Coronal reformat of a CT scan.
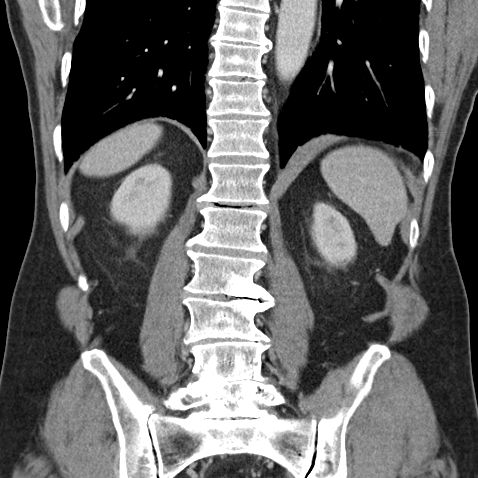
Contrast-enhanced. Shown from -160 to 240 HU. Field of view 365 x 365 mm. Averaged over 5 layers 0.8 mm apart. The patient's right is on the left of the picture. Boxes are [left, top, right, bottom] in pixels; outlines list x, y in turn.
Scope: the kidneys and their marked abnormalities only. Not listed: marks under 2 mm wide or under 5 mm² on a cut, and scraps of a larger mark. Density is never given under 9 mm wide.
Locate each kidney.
Right kidney tissue: outline [147, 163, 158, 163, 167, 170, 171, 177, 171, 195, 167, 210, 163, 218, 150, 232, 143, 235, 135, 234, 130, 230, 128, 226, 116, 220, 113, 217, 111, 205, 114, 194, 126, 177, 134, 170]. Left kidney tissue: outline [317, 202, 325, 202, 332, 205, 345, 217, 349, 223, 357, 246, 356, 255, 351, 262, 336, 265, 325, 260, 320, 254, 312, 235, 313, 210].
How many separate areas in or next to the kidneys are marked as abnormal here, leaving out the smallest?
None.
No focal abnormality is marked in either kidney on this image.